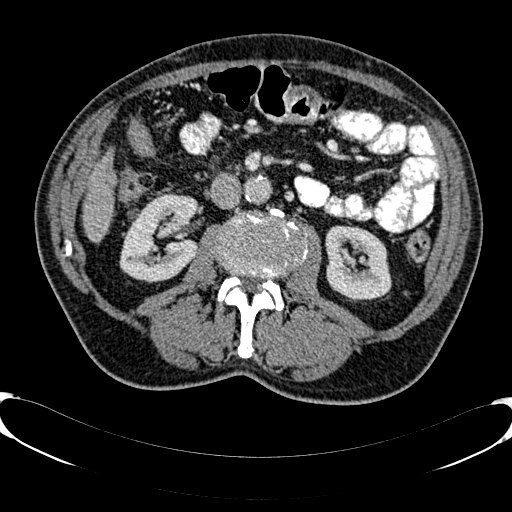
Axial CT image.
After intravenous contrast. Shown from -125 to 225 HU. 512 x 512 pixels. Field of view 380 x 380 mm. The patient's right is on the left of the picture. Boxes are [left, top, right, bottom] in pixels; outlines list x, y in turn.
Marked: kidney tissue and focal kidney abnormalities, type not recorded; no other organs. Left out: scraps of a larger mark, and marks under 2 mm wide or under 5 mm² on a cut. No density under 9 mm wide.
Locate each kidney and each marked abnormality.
Right kidney tissue: outline [169, 194, 188, 196, 195, 199, 198, 202, 198, 213, 188, 220, 182, 220, 178, 215, 174, 213, 169, 213, 160, 222, 157, 228, 156, 234, 153, 238, 153, 243, 147, 253, 148, 260, 154, 265, 159, 264, 164, 259, 166, 246, 184, 239, 193, 239, 196, 241, 199, 244, 199, 251, 182, 271, 165, 281, 151, 282, 135, 280, 130, 275, 123, 274, 120, 268, 120, 258, 123, 249, 123, 244, 130, 228, 138, 219, 142, 212, 141, 210, 149, 203, 158, 200, 163, 196, 168, 196], cut through its mid portion. The left renal parenchyma is at [324, 223, 393, 303].
| Finding and side | Description | Size on this cut | Attenuation | Position |
|---|---|---|---|---|
| lesion, right kidney | anterolateral part | 11 mm | - | [127, 207, 143, 222] |
No lesion is recorded in the left kidney on this cut.